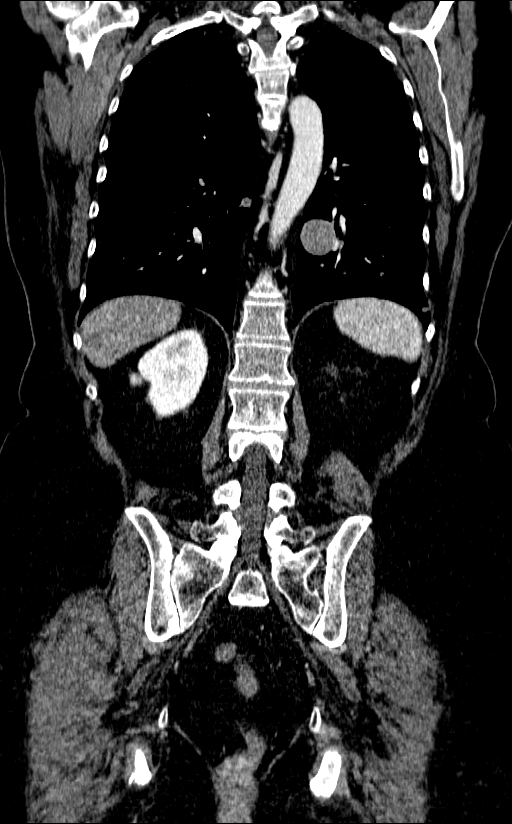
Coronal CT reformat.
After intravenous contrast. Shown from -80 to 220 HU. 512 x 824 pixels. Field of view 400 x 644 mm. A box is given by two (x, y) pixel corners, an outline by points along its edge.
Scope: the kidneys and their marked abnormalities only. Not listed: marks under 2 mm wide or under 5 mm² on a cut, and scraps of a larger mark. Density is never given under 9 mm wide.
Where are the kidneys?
The right renal parenchyma is at (129, 326)-(209, 419). The left kidney is not seen on this cut.
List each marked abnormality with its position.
No abnormality is recorded in the right kidney on this cut.